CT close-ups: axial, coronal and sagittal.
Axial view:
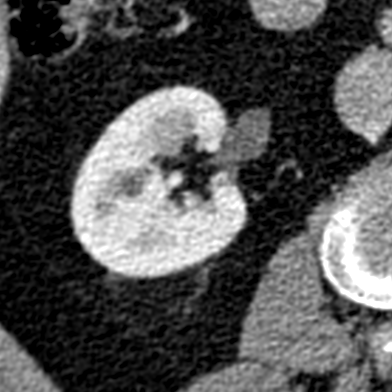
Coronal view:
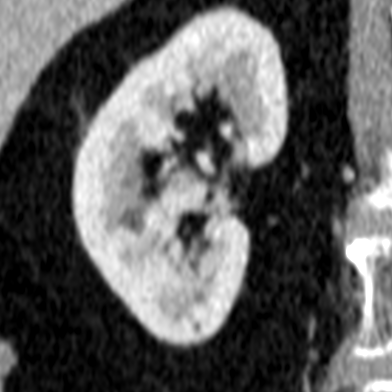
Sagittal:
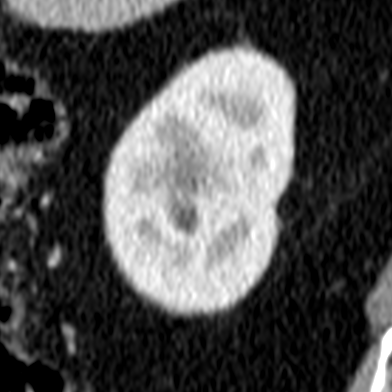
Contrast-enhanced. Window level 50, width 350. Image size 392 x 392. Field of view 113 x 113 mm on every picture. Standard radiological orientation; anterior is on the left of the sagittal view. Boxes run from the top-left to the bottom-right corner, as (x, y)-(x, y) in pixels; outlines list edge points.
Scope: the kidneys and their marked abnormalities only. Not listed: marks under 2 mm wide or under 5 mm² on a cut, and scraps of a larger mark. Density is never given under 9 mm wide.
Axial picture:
Right kidney tissue: (68, 81)-(249, 281).
The right kidney has a focal lesion of 7 x 7 mm, outline (127, 175) (136, 175) (143, 182) (143, 194) (142, 195) (139, 195) (136, 198) (127, 198) (121, 192) (120, 183).
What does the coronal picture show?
Right kidney tissue: outline (222, 10) (242, 12) (259, 22) (273, 35) (278, 46) (279, 56) (284, 64) (288, 105) (287, 130) (284, 140) (279, 144) (275, 155) (269, 161) (259, 164) (251, 163) (243, 156) (238, 134) (231, 124) (229, 109) (220, 96) (210, 94) (199, 97) (192, 105) (185, 106) (174, 118) (173, 124) (175, 129) (166, 144) (162, 147) (153, 148) (139, 161) (137, 170) (140, 179) (140, 203) (135, 208) (126, 210) (121, 216) (121, 222) (129, 230) (137, 234) (142, 232) (145, 227) (144, 214) (146, 210) (161, 200) (166, 188) (173, 179) (182, 179) (199, 195) (199, 201) (195, 208) (167, 217) (165, 235) (160, 244) (168, 260) (179, 266) (192, 265) (199, 254) (207, 247) (208, 227) (216, 212) (222, 208) (229, 208) (242, 222) (248, 236) (247, 265) (240, 291) (231, 304) (222, 325) (203, 344) (190, 346) (166, 344) (139, 320) (110, 285) (100, 268) (93, 261) (85, 243) (81, 239) (73, 203) (75, 168) (79, 148) (86, 138) (94, 118) (116, 93) (118, 87) (132, 72) (134, 67) (161, 51) (187, 24) (194, 22) (203, 14).
10 x 8 mm focal lesion of the right kidney, outline (144, 200) (150, 201) (144, 216) (146, 228) (139, 235) (127, 230) (121, 224) (120, 216) (124, 210) (133, 208).
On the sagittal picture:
The right renal parenchyma is at (103, 44)-(298, 316).
The right kidney has a focal lesion of 9 x 6 mm, outline (176, 206) (194, 210) (196, 213) (197, 224) (193, 234) (191, 235) (187, 234) (178, 228) (175, 219) (175, 208).
The focal lesion at (118, 173)-(145, 200) (axial), (118, 198)-(152, 237) (coronal) and (173, 204)-(199, 237) (sagittal) is one and the same: right kidney, at the junction of the lower pole and mid portion, 9 x 7 x 10 mm (transverse x AP x craniocaudal).